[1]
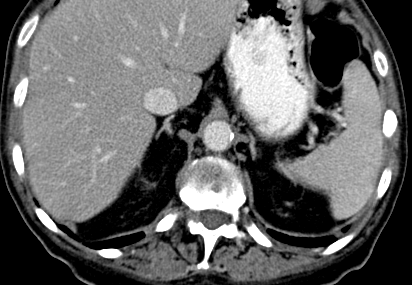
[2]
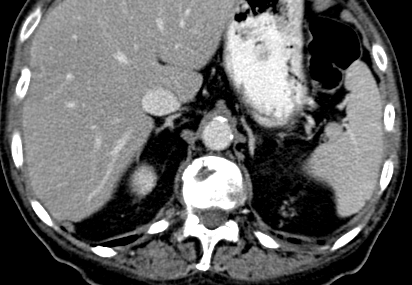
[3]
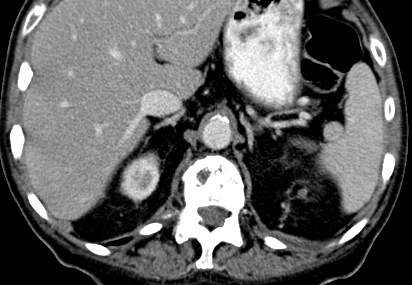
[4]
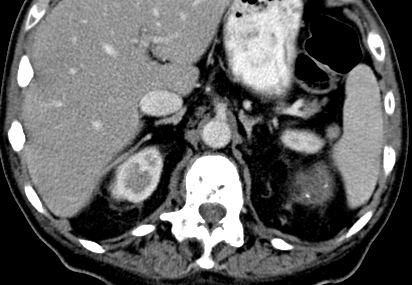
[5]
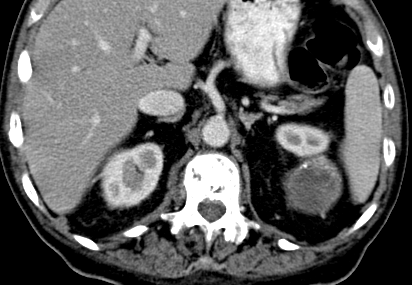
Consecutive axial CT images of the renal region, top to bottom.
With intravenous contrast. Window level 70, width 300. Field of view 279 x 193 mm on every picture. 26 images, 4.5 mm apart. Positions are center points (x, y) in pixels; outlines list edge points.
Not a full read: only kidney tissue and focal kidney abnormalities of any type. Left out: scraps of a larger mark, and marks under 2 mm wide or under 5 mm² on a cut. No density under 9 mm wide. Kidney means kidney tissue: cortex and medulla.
Right kidney: first seen on image 2. The left kidney comes into view on image 4. Image 4: right kidney center (137, 175) and left kidney center (302, 141). The left kidney shows a focal abnormality that goes on past image 5.
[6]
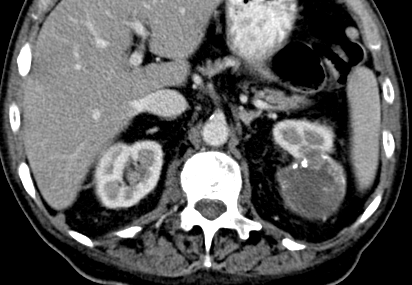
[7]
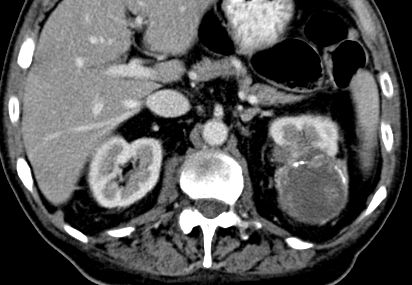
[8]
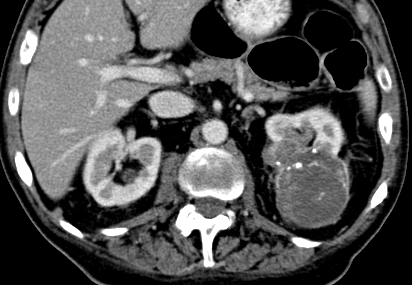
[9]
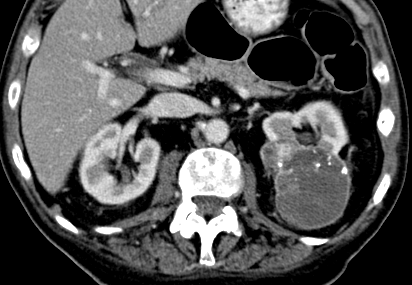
On image 9, right kidney center (119, 164) and left kidney outline (314, 102) (326, 102) (331, 104) (340, 113) (345, 122) (346, 141) (337, 156) (330, 153) (325, 147) (321, 146) (301, 147) (288, 140) (269, 140) (265, 130) (263, 129) (263, 121) (265, 122) (276, 112) (290, 112) (290, 114) (295, 115) (305, 105). The left kidney shows a focal abnormality that goes on past image 9.
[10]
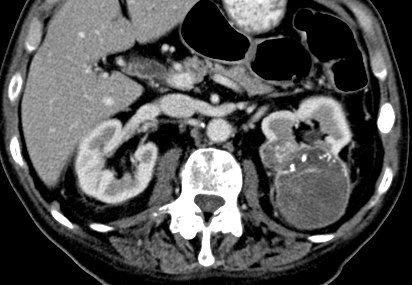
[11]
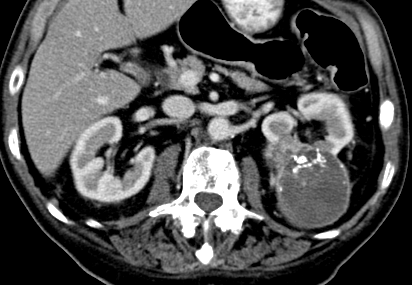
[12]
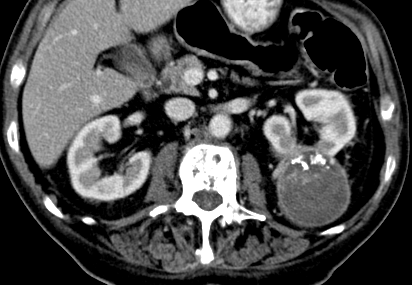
On image 10, right kidney center (116, 161) and left kidney outline (312, 97) (328, 97) (337, 101) (346, 114) (351, 135) (348, 143) (337, 156) (329, 150) (313, 144) (315, 140) (322, 140) (325, 136) (321, 132) (318, 123) (315, 121) (305, 121) (297, 125) (298, 126) (295, 128) (294, 131) (294, 137) (297, 141) (296, 142) (284, 139) (268, 140) (265, 134) (263, 134) (262, 123) (263, 120) (268, 116) (275, 112) (282, 111) (297, 112) (302, 101). A focal abnormality on the left continues beyond image 12.
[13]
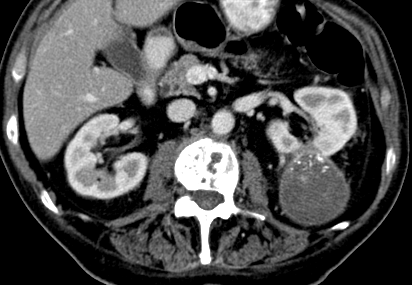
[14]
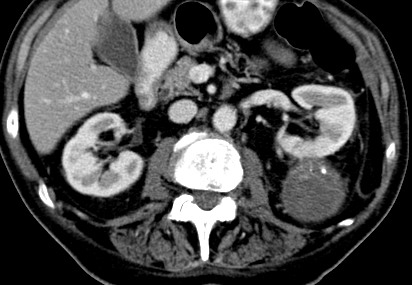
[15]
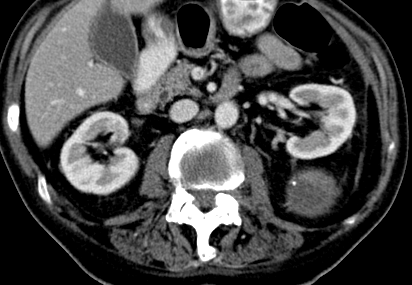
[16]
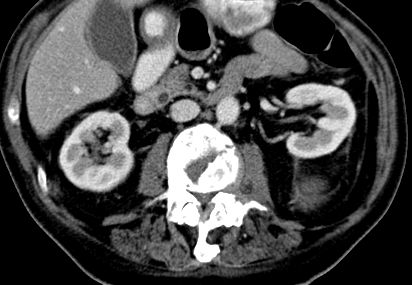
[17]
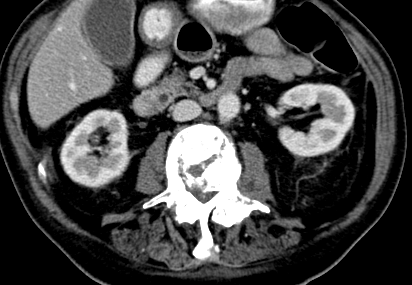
Image 14: right kidney center (103, 154) and left kidney outline (309, 85) (332, 86) (333, 88) (339, 88) (340, 90) (348, 94) (352, 99) (355, 108) (355, 129) (352, 131) (352, 135) (341, 148) (331, 156) (327, 157) (325, 160) (321, 157) (320, 158) (315, 156) (307, 156) (303, 158) (299, 162) (297, 159) (293, 164) (290, 158) (279, 146) (276, 135) (278, 133) (292, 133) (289, 135) (307, 139) (313, 137) (317, 133) (318, 124) (315, 120) (314, 112) (320, 108) (317, 106) (309, 112) (299, 106) (292, 97) (292, 94) (298, 89) (297, 88). The left kidney has a focal abnormality of 72 x 56 mm, seen from image 4 to 16; on image 9 it is at outline (272, 140) (289, 140) (302, 147) (326, 147) (331, 153) (340, 157) (346, 163) (351, 175) (351, 189) (346, 209) (337, 221) (317, 229) (303, 229) (296, 227) (283, 219) (276, 210) (275, 177) (264, 166) (260, 158) (261, 147); attenuation near 45 HU, lower than the kidney tissue beside it (about 95 HU), with spots above 300 HU.
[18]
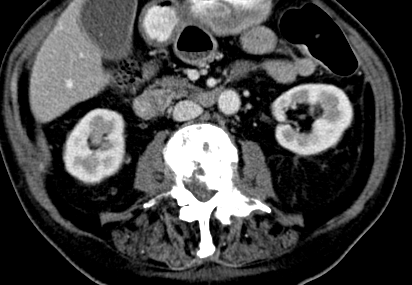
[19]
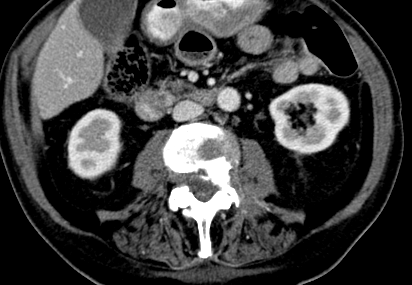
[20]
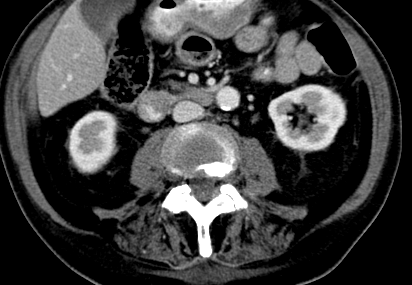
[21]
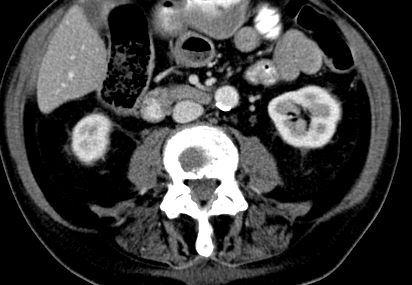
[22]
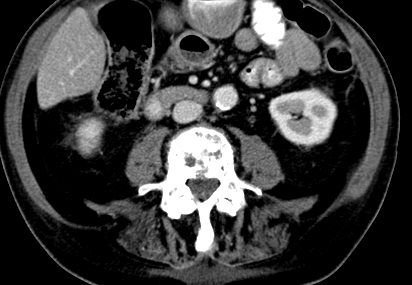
Image 19: right kidney center (94, 144) and left kidney center (309, 119). Images 18 to 22: no focal abnormality recorded. The right kidney ends on image 22.
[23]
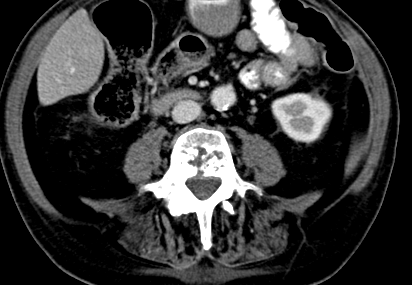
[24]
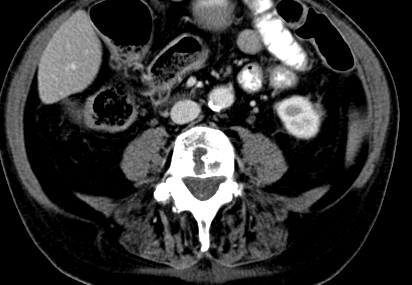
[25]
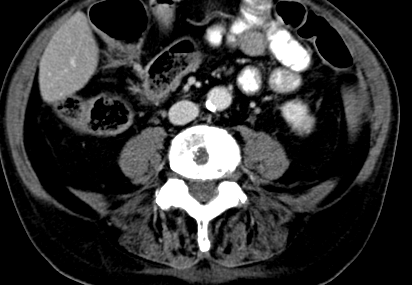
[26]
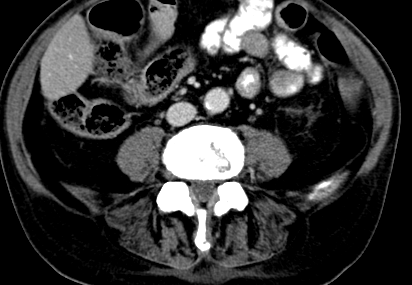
Image 23: left kidney center (301, 118). Images 23 to 26: no focal abnormality recorded. The left kidney ends on image 25.
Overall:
Right kidney: about 11 cm long, about 130 mL of kidney tissue, no marked focal abnormalities.
The left kidney has about 120 mL of tissue and one marked focal abnormality.